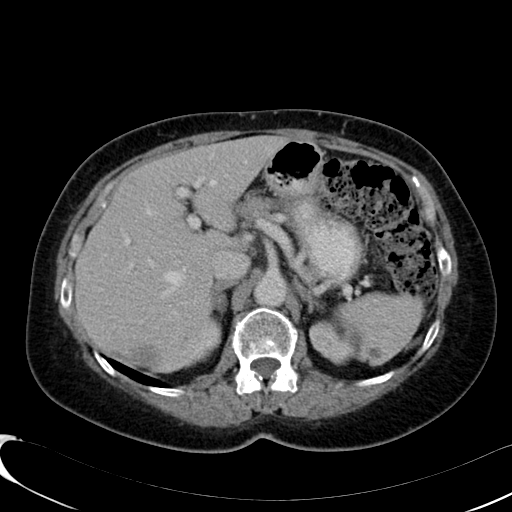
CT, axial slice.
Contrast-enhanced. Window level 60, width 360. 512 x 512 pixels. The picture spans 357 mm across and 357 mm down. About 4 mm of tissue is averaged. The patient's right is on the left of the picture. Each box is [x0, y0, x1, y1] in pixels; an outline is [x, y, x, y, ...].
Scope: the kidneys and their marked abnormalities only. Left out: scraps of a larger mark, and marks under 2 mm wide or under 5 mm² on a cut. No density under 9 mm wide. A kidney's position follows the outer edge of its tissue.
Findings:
The right renal parenchyma is at [192, 321, 223, 362], cut through its upper pole. The left renal parenchyma is at [307, 319, 353, 365]; the slice crosses its upper pole.
No abnormality is recorded in either kidney on this cut.